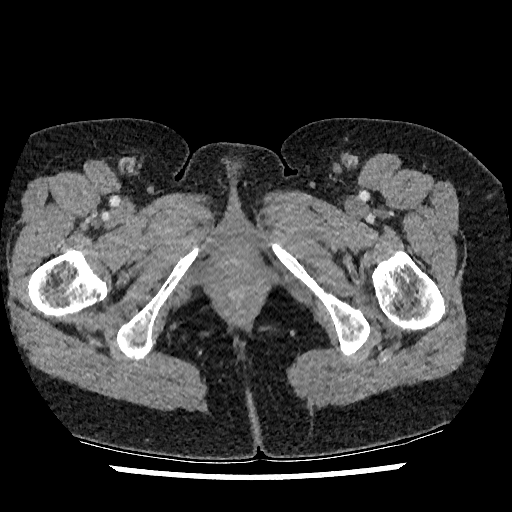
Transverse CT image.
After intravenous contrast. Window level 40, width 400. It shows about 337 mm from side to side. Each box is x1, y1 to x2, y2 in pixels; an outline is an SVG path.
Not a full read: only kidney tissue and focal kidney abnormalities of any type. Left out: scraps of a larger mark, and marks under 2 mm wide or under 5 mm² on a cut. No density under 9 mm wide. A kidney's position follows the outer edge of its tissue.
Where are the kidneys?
This slice is about 22 cm below the level of the kidneys and shows no kidney.
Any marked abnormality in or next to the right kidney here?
No.
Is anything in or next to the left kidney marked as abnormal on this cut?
No.